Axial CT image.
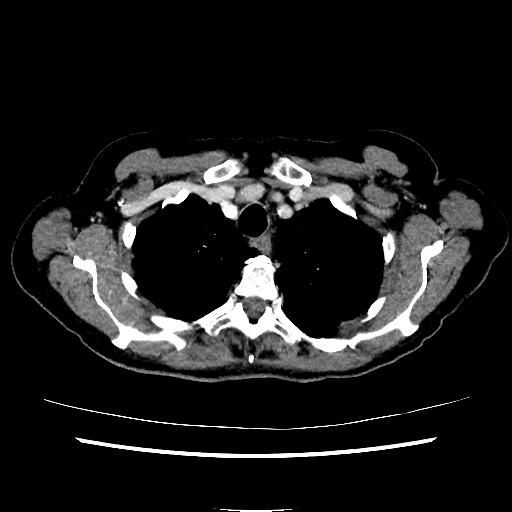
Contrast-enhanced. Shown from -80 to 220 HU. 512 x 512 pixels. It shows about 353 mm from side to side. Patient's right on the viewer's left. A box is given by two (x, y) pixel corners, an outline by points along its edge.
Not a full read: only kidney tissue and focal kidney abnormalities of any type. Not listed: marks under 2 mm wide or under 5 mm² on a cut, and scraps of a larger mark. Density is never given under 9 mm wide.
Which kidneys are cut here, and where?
The slice lies above the level of the kidneys, by roughly 21 cm; no kidney tissue is cut.
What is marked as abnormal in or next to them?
None.